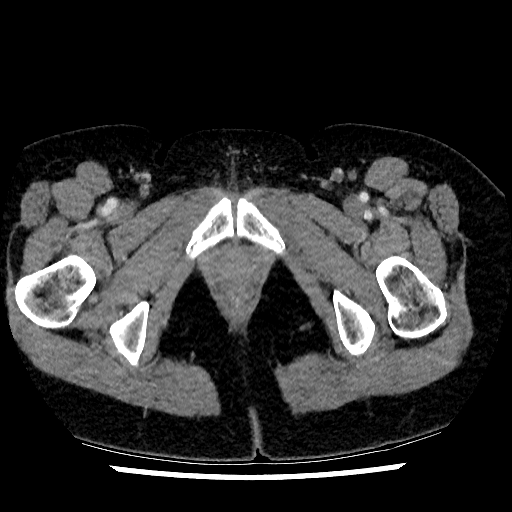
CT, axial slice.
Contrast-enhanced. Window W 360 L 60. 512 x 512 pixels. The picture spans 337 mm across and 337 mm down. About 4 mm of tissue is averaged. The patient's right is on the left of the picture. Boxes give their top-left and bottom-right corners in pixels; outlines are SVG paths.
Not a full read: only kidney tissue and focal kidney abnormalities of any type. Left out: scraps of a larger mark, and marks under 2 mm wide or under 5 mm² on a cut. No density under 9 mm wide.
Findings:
This slice is roughly 21 cm below the level of the kidneys and shows no kidney.